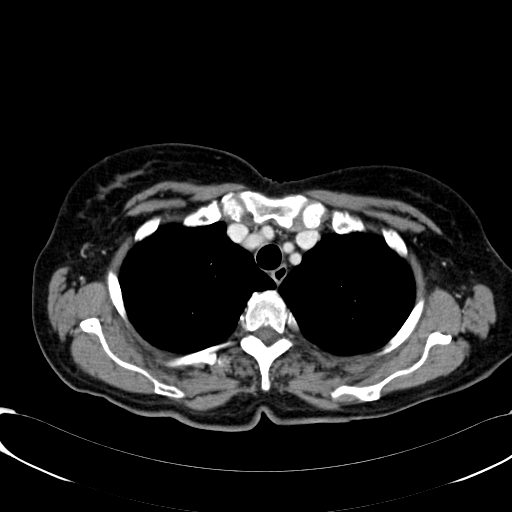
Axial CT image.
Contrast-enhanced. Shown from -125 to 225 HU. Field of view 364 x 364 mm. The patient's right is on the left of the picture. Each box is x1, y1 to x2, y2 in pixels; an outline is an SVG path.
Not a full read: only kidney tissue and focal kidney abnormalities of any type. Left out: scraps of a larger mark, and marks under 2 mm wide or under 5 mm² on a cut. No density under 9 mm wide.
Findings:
This slice is about 24 cm above the level of the kidneys and shows no kidney.